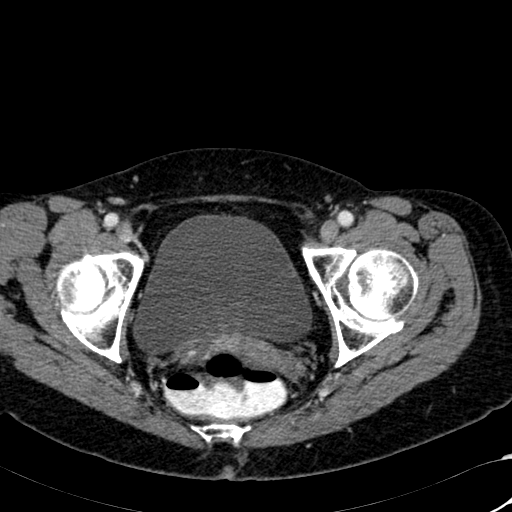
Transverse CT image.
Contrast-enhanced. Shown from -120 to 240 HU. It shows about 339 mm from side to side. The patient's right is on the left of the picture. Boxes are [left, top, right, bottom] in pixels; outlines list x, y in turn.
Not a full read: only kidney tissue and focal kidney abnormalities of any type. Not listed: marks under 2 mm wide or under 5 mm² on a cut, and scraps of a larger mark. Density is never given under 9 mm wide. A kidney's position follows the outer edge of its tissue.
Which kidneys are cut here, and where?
The slice lies below the level of the kidney, by about 16 cm; no kidney tissue is cut.
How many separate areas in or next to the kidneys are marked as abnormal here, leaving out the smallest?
None.